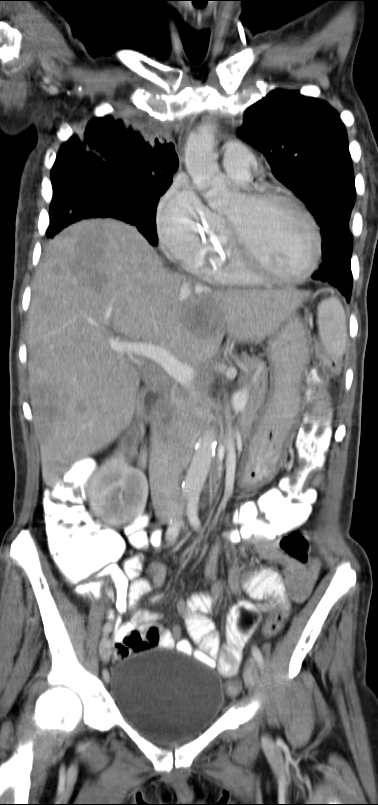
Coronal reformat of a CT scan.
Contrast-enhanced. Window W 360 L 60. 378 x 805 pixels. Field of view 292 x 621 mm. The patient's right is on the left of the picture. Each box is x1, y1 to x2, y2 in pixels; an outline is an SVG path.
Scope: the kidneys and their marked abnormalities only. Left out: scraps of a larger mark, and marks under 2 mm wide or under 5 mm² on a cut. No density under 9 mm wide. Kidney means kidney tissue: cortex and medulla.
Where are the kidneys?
Right kidney tissue: x1=87 y1=455 x2=150 y2=527. The left kidney is not seen on this cut.
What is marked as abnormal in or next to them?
No focal abnormality is marked in the right kidney on this image.